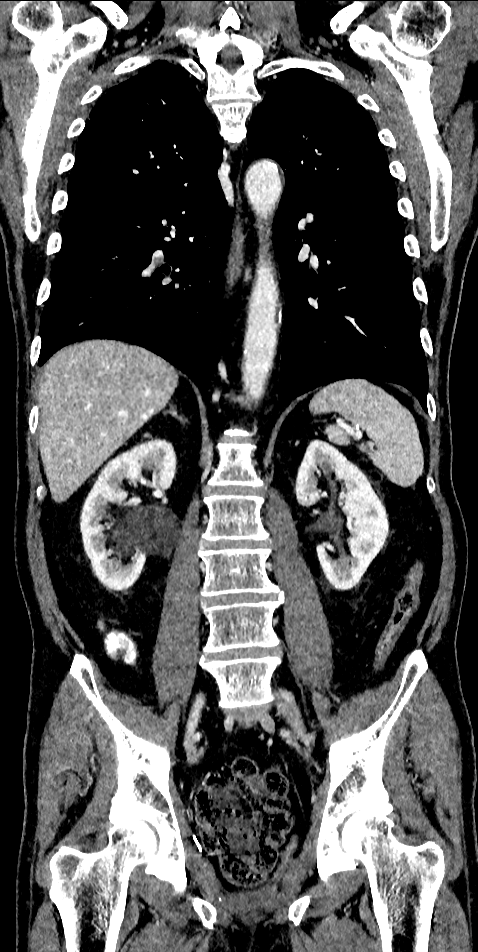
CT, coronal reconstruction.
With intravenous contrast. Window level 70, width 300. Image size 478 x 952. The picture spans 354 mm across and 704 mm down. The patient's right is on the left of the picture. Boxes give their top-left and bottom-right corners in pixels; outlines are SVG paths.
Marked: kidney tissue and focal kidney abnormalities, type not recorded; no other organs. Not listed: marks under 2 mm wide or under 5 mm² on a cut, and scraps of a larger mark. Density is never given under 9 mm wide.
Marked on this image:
Right kidney tissue: outline M158 439L168 442L172 446L176 455V475L169 487L163 488L160 483L154 481L153 473L151 471L145 469L141 473V477L136 484L130 483L128 481H125L123 483L120 489L126 493V499L109 504L106 514L102 521L104 534L106 536V547L108 550L112 551L111 557L113 559H122L124 563H128L135 553H145V562L143 564L142 572L134 585L129 590L113 591L108 589L105 585H103L96 577L93 571L92 563L85 551L83 536L81 534V513L83 511L84 503L89 492L95 484L100 473L107 464L118 455L135 448L140 444Z. Left kidney tissue: outline M314 439H320L331 444L365 474L373 490L383 503L387 514L388 535L383 548L369 565L360 582L353 589L347 591L337 590L330 585L320 566L318 554L316 552V548L318 546L328 545L327 552L334 559H341L343 557L348 558L352 554L350 552V538L352 536V533L349 529L347 516L343 512V504L345 502V500L342 496L343 484L337 479L332 471H321L316 474V478L318 481V488L322 498L314 505L310 507H304L296 497L295 488L298 471L303 461V458L306 454L308 445Z.
No focal lesion is recorded in either kidney on this cut.